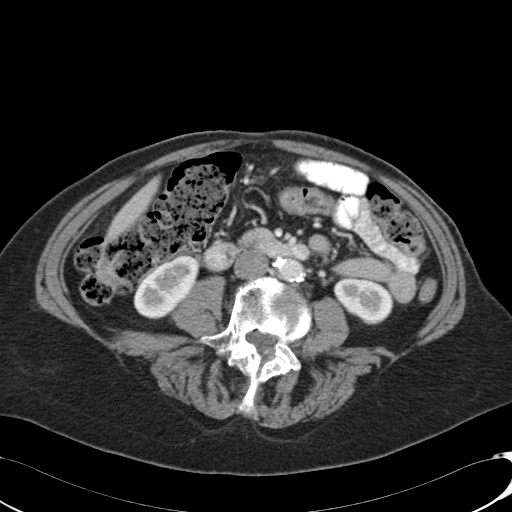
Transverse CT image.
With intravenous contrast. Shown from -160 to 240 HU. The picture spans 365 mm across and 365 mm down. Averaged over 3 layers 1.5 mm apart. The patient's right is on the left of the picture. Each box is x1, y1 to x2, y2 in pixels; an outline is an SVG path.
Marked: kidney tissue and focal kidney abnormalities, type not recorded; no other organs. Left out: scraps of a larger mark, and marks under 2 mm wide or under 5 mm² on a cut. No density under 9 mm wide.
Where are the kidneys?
Right kidney tissue: x1=132 y1=254 x2=200 y2=320; the slice crosses its lower pole. Left kidney tissue: x1=332 y1=277 x2=395 y2=326; the slice crosses its lower pole.
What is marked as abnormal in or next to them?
- Right renal focal lesion, at x1=184 y1=268 x2=191 y2=275; under 5 mm on this cut.
No focal lesion is recorded in the left kidney on this cut.